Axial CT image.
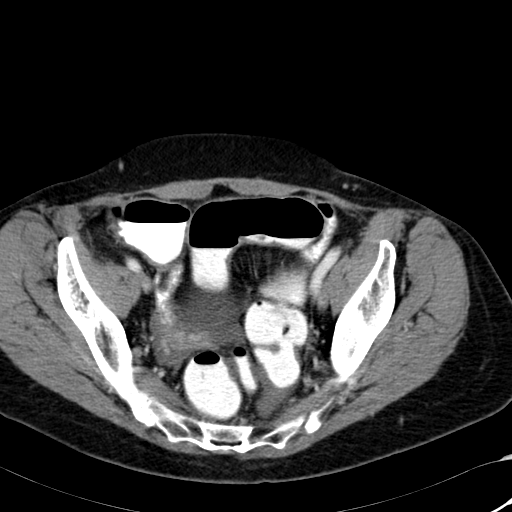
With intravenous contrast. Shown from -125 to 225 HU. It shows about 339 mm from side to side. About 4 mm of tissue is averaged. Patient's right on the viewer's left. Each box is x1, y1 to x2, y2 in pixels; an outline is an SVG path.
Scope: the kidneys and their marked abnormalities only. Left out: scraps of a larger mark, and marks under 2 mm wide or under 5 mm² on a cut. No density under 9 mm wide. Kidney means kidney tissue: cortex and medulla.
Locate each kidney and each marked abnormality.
This slice is about 12 cm below the level of the kidney and shows no kidney.